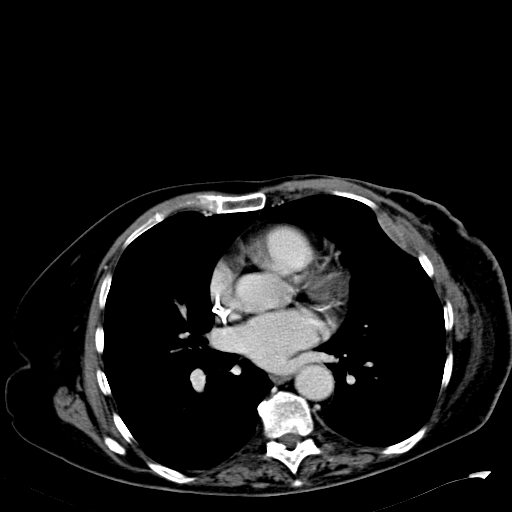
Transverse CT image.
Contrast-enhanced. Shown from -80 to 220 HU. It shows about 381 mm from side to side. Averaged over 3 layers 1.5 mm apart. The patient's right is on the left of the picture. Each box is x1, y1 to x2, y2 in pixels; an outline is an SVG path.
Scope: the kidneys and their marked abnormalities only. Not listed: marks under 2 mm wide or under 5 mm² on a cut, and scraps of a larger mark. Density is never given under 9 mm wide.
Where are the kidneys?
The slice lies above the level of the kidneys, by roughly 8 cm; no kidney tissue is cut.
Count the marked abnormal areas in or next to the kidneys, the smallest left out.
None.